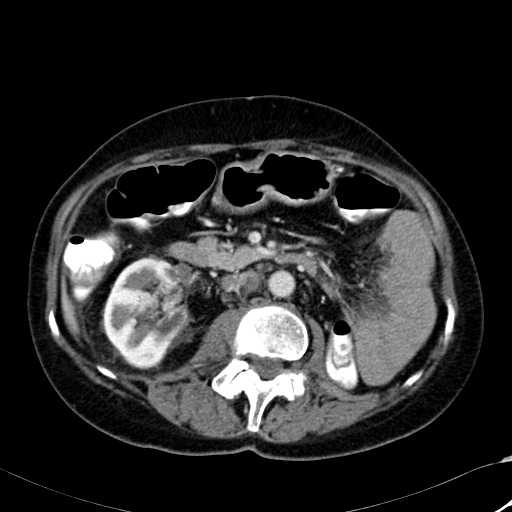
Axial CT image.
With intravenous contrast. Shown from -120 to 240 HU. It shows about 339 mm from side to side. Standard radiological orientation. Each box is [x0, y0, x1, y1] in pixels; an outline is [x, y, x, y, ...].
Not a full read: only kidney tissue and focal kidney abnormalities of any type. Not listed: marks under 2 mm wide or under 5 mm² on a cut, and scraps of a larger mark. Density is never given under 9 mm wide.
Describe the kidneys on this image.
Right kidney [102, 257, 193, 369], cut through its mid portion. The left renal fossa holds no kidney.